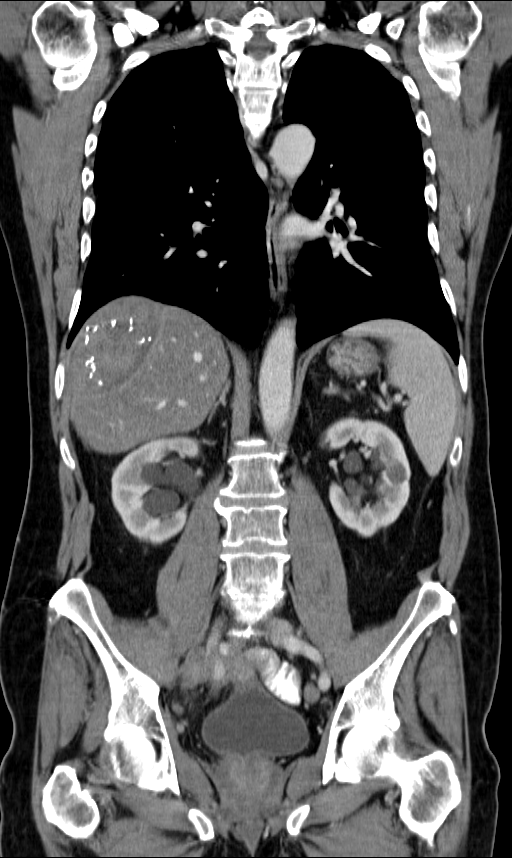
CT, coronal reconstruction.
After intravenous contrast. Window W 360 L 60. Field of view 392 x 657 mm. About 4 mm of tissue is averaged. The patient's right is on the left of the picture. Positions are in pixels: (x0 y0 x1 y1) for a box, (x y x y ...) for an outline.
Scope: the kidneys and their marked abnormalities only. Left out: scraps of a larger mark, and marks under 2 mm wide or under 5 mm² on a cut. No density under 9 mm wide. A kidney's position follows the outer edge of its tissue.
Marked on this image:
Right kidney (110 435 201 545). The left renal parenchyma is at (322 416 413 539).
17 x 16 mm focal lesion of the left kidney, at (385 463 408 487); mean about 30 HU, darker than the nearby kidney tissue (about 90 HU).
No focal lesion is recorded in the right kidney on this cut.